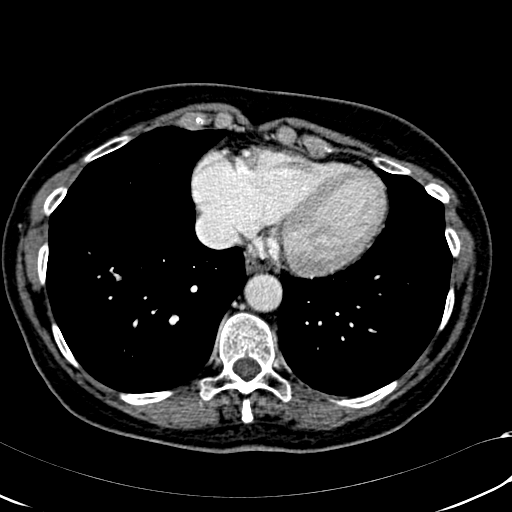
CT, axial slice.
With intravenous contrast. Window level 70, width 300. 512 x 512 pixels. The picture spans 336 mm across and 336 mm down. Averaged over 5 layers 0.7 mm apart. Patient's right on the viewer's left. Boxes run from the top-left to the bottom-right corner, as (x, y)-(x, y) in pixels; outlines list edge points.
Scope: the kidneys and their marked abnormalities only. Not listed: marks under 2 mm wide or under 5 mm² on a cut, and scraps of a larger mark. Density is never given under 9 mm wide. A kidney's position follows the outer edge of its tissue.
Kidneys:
No kidney is on this slice, which lies roughly 7 cm above the level of the kidneys.